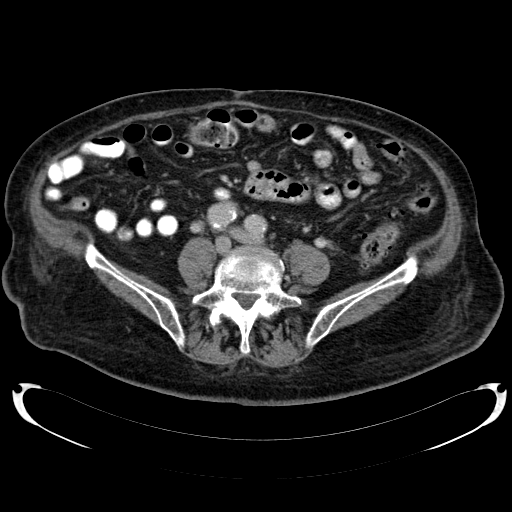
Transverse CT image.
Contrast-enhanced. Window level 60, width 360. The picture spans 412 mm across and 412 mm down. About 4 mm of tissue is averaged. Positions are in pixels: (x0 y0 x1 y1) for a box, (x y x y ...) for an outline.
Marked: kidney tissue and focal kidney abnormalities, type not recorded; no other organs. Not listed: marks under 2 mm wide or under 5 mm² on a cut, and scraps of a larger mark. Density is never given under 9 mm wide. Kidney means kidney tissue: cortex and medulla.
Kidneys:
The slice lies below the level of the kidneys, by roughly 3 cm; no kidney tissue is cut.